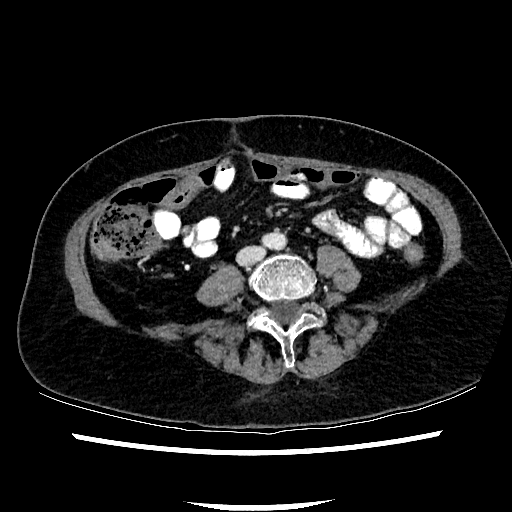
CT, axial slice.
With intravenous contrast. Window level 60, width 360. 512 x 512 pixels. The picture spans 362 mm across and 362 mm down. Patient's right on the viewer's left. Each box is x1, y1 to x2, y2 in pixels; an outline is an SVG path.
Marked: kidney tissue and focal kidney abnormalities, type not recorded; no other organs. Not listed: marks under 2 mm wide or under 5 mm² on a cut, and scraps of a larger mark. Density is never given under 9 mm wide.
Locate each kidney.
No kidney is on this slice, which lies less than 3 cm below the level of the kidneys.
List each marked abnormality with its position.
None.